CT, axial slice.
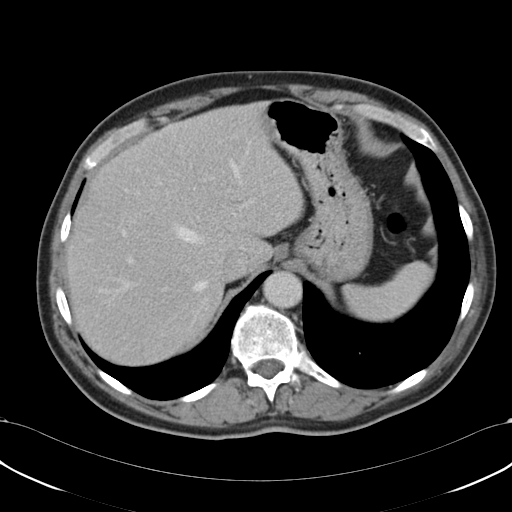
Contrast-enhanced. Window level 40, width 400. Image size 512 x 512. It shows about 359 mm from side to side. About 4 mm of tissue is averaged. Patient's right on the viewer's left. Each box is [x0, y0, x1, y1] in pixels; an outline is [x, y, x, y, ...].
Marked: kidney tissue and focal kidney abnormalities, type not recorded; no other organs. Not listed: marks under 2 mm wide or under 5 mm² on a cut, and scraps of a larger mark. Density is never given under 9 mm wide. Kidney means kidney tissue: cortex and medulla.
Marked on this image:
This slice is roughly 4 cm above the level of the kidneys and shows no kidney.